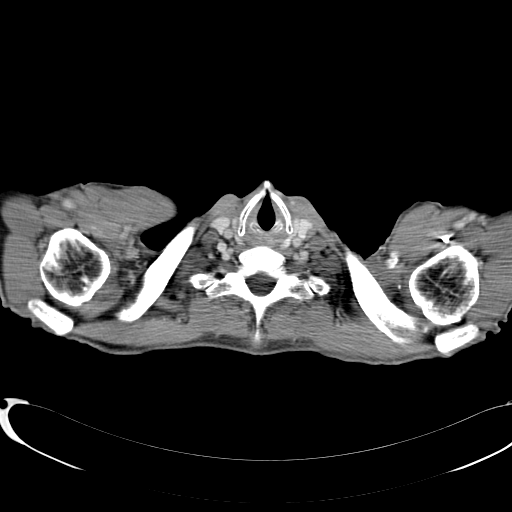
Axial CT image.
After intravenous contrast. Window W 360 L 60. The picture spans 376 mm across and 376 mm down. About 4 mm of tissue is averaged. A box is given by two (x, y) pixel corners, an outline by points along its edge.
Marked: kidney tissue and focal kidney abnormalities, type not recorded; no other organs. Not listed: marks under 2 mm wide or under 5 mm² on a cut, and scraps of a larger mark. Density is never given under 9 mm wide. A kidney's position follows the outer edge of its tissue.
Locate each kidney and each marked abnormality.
The slice lies above the level of the kidneys, by roughly 27 cm; no kidney tissue is cut.